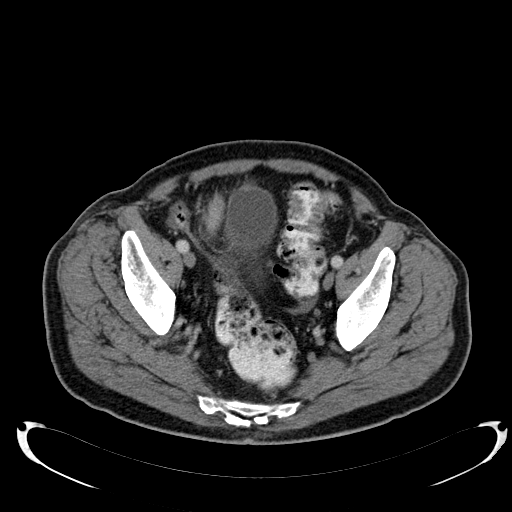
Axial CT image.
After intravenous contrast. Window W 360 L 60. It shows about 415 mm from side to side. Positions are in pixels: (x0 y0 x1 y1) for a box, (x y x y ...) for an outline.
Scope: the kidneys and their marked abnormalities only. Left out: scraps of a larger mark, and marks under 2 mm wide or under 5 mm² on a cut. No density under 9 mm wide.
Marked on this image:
This slice is roughly 11 cm below the level of the kidneys and shows no kidney.